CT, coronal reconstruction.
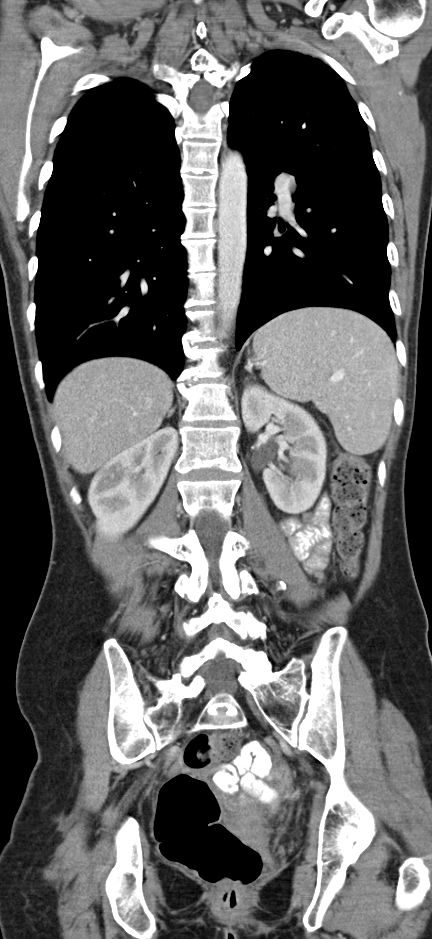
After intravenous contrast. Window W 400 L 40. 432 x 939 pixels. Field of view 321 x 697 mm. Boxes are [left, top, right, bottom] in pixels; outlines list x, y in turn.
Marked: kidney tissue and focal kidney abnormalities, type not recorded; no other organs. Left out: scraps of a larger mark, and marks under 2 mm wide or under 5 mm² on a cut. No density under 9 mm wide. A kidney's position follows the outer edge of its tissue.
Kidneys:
Right kidney tissue: outline [167, 426, 172, 427, 177, 433, 177, 445, 171, 464, 158, 493, 152, 503, 133, 527, 111, 540, 103, 541, 95, 527, 97, 519, 90, 504, 89, 489, 91, 481, 106, 461, 122, 450, 142, 440, 157, 430]. Left kidney tissue: outline [250, 386, 259, 386, 282, 399, 302, 407, 315, 420, 323, 434, 327, 449, 325, 477, 318, 497, 311, 508, 305, 512, 299, 514, 289, 514, 283, 512, 277, 507, 268, 492, 263, 480, 264, 470, 270, 464, 273, 464, 279, 468, 285, 475, 289, 475, 291, 469, 291, 460, 289, 453, 293, 446, 289, 439, 285, 436, 280, 422, 273, 415, 272, 415, 269, 421, 255, 433, 249, 431, 245, 427, 241, 414, 241, 400, 244, 391].
No focal abnormality is marked in the left kidney on this image.